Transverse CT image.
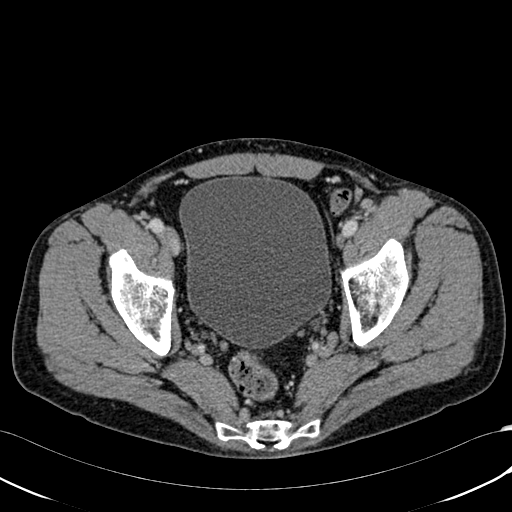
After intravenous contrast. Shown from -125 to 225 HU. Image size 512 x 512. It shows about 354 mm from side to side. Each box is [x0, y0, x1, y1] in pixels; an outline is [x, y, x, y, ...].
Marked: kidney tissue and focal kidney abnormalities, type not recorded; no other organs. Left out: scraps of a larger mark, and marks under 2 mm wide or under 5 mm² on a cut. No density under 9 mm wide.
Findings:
The slice lies below the level of the kidneys, by roughly 13 cm; no kidney tissue is cut.